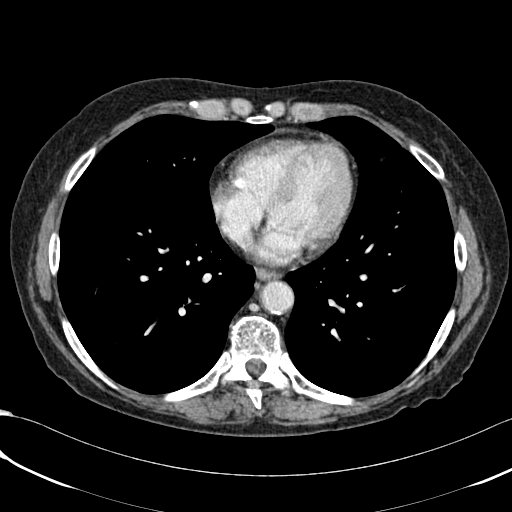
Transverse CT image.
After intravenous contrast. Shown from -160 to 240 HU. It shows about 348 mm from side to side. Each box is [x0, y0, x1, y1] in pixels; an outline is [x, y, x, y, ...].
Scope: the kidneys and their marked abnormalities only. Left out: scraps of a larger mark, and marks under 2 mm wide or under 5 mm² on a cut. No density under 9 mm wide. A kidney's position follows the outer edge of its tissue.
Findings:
This slice is about 9 cm above the level of the kidneys and shows no kidney.